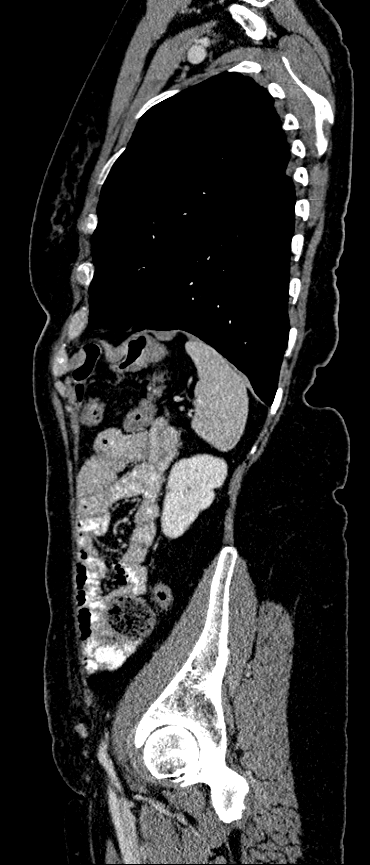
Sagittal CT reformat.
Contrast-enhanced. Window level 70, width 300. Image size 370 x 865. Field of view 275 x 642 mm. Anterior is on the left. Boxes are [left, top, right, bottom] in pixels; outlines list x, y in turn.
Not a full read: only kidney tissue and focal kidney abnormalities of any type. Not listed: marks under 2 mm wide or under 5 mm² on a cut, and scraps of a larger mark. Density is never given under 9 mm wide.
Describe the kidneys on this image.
The left renal parenchyma is at [159, 452, 229, 541].
No abnormality is recorded in the left kidney on this cut.